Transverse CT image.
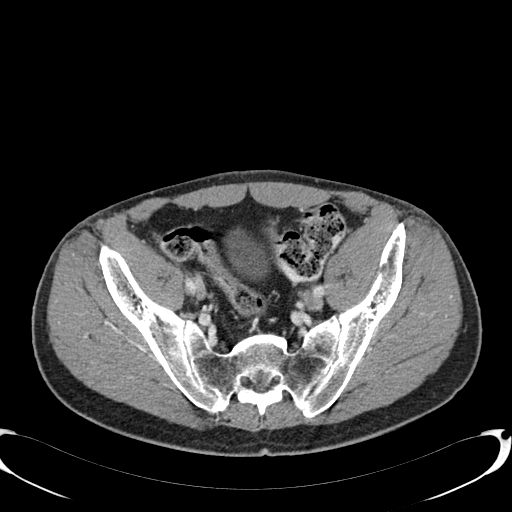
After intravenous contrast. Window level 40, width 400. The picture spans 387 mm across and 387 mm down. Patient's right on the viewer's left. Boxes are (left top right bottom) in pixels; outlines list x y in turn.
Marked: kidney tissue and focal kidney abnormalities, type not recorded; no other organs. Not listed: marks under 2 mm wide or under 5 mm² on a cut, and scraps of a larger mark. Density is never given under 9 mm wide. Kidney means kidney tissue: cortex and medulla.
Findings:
No kidney is on this slice, which lies about 15 cm below the level of the kidney.